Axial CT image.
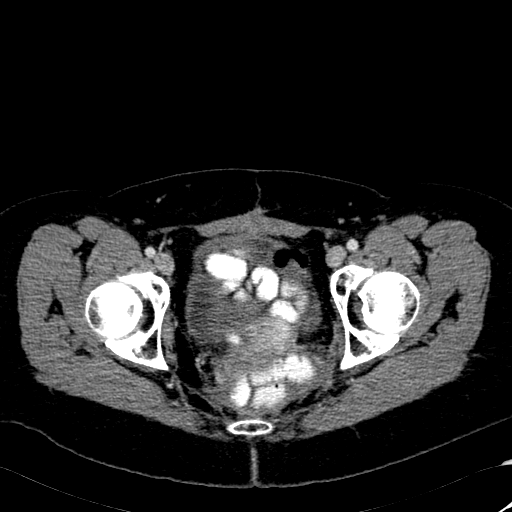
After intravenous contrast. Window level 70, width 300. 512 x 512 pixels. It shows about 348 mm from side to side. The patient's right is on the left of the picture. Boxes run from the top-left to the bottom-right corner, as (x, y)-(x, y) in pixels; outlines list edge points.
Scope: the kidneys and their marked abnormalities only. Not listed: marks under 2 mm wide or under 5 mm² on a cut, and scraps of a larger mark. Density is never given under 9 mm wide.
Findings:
This slice is about 13 cm below the level of the kidneys and shows no kidney.